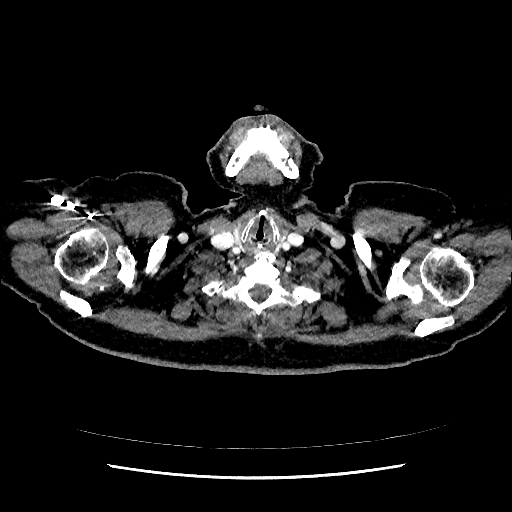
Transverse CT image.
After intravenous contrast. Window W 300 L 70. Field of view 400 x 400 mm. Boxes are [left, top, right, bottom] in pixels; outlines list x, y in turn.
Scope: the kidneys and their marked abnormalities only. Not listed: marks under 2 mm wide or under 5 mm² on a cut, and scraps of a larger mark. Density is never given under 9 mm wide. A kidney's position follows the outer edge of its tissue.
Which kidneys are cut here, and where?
No kidney is on this slice, which lies about 22 cm above the level of the kidneys.
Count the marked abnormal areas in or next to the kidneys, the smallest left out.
None.